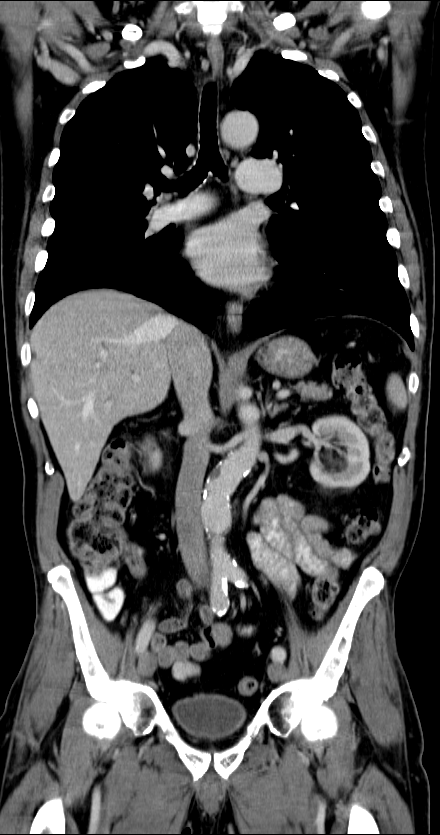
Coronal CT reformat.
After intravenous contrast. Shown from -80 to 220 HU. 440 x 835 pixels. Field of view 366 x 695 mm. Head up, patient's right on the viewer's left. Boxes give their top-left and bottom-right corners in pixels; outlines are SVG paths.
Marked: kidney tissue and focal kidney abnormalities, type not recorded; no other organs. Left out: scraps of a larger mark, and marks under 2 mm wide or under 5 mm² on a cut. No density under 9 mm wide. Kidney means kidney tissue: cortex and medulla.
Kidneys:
The right renal parenchyma is at x1=145 y1=438 x2=164 y2=473. Left kidney x1=308 y1=414 x2=372 y2=490.
The right kidney shows no marked focal abnormality here.